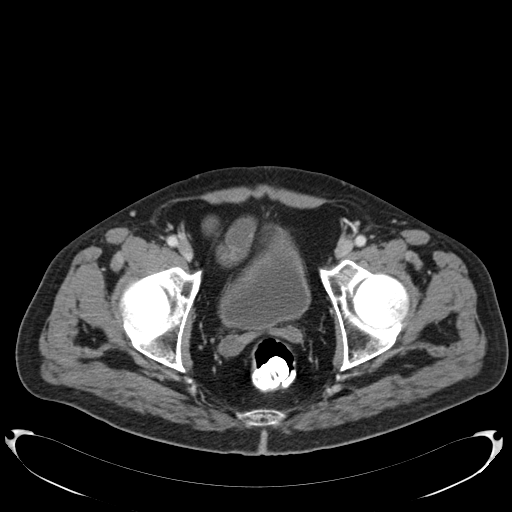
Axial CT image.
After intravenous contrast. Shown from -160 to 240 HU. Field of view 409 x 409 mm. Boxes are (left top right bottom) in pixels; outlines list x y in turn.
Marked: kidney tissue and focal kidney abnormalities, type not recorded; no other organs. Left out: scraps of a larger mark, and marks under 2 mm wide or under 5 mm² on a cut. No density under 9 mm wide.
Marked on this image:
No kidney is on this slice, which lies about 17 cm below the level of the kidneys.